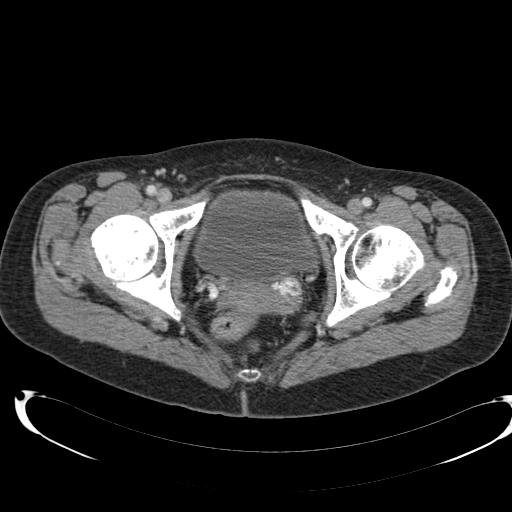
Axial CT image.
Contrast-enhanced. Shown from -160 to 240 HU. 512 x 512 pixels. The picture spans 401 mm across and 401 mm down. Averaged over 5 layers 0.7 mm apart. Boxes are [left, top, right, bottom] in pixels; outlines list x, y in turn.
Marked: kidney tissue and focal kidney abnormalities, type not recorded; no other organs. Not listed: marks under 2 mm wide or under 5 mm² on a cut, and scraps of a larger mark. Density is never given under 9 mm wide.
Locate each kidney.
This slice is roughly 14 cm below the level of the kidneys and shows no kidney.
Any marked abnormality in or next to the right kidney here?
No.
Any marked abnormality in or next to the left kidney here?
No.